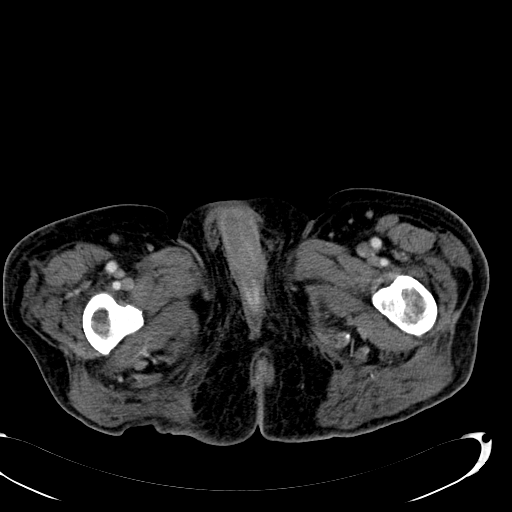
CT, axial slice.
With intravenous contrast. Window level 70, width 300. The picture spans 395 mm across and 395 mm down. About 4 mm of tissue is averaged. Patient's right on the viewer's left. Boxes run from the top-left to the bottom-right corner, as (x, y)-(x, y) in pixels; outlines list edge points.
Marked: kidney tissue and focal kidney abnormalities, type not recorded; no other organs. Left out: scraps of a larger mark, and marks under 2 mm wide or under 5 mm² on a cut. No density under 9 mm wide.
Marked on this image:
The slice lies below the level of the kidneys, by about 20 cm; no kidney tissue is cut.